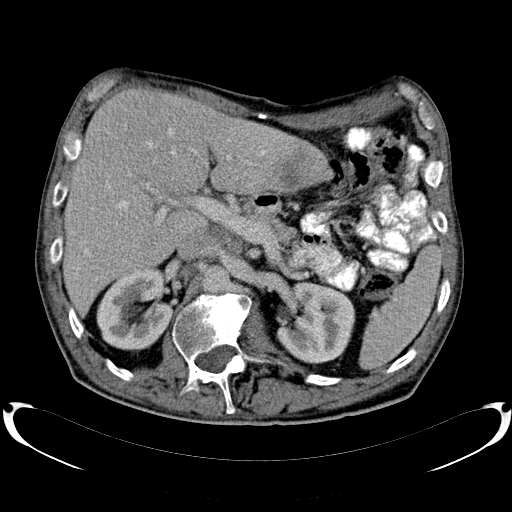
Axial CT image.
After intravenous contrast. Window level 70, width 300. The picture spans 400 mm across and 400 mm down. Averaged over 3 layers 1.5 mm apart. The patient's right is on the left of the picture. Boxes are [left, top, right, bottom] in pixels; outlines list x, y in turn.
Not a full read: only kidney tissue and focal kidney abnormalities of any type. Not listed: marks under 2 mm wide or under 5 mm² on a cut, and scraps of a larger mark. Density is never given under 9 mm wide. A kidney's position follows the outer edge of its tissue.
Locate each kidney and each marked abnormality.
Right kidney tissue: outline [146, 269, 157, 269, 163, 273, 165, 280, 164, 287, 166, 288, 166, 293, 165, 292, 159, 298, 152, 301, 141, 301, 139, 298, 138, 298, 137, 300, 130, 303, 128, 306, 124, 308, 124, 318, 132, 324, 135, 323, 147, 310, 153, 307, 156, 303, 165, 303, 166, 305, 172, 308, 172, 319, 170, 320, 170, 323, 166, 327, 163, 334, 154, 343, 152, 343, 150, 346, 146, 348, 122, 349, 111, 346, 102, 337, 99, 325, 97, 324, 97, 310, 99, 309, 100, 302, 104, 297, 105, 293, 109, 290, 111, 285, 116, 280, 118, 280, 124, 275, 132, 273, 133, 271]. Left kidney tissue: outline [300, 283, 324, 285, 325, 287, 333, 288, 336, 291, 346, 294, 349, 300, 352, 302, 353, 307, 355, 308, 355, 323, 353, 324, 351, 338, 349, 339, 347, 347, 342, 355, 335, 358, 332, 361, 322, 362, 321, 364, 311, 364, 310, 362, 302, 361, 299, 358, 294, 357, 280, 343, 278, 336, 276, 335, 280, 326, 282, 325, 293, 330, 294, 323, 296, 322, 297, 317, 303, 314, 300, 304, 294, 298, 293, 291, 293, 288], cut through its middle third.
No abnormality is recorded in either kidney on this cut.